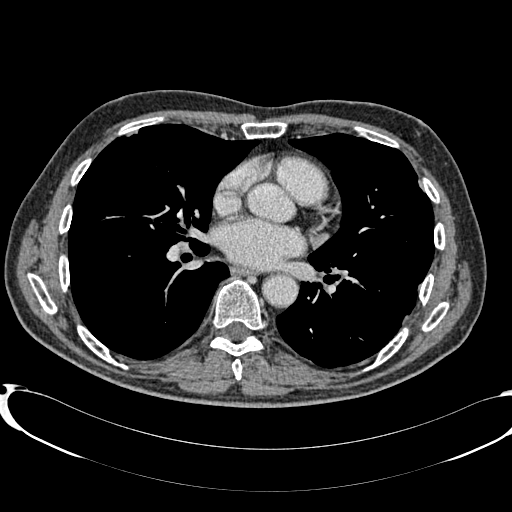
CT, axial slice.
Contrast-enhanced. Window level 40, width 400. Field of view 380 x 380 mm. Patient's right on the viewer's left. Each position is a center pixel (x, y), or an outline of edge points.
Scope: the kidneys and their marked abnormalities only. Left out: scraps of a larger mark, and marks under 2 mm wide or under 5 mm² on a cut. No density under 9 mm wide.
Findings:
The slice lies above the level of the kidney, by roughly 17 cm; no kidney tissue is cut.